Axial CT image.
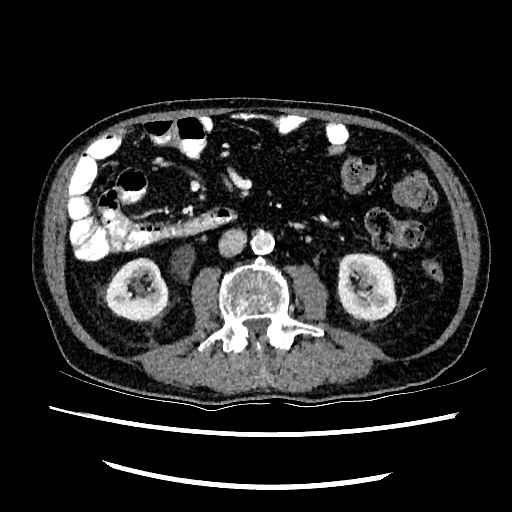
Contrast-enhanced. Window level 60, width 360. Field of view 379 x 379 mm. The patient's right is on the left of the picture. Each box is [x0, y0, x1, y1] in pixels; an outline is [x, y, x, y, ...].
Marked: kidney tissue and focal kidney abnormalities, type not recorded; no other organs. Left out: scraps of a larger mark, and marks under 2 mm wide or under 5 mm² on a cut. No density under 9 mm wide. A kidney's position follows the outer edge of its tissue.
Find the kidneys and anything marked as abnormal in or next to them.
The right renal parenchyma is at [105, 256, 170, 322], cut through its lower pole. Left kidney tissue: [336, 251, 398, 322]; the slice crosses its lower pole.
No focal abnormality is marked in either kidney on this image.